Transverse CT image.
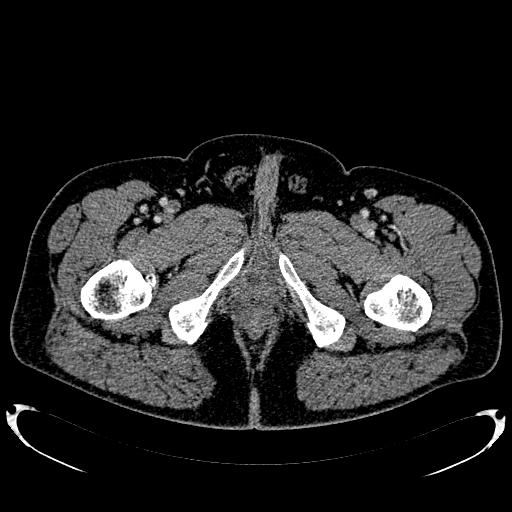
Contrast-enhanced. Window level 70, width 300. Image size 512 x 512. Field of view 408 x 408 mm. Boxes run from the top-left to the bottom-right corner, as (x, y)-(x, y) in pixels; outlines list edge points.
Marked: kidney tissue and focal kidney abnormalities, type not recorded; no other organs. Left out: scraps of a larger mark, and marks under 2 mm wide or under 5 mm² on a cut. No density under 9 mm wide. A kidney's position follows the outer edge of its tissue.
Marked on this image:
The slice lies below the level of the kidneys, by roughly 20 cm; no kidney tissue is cut.